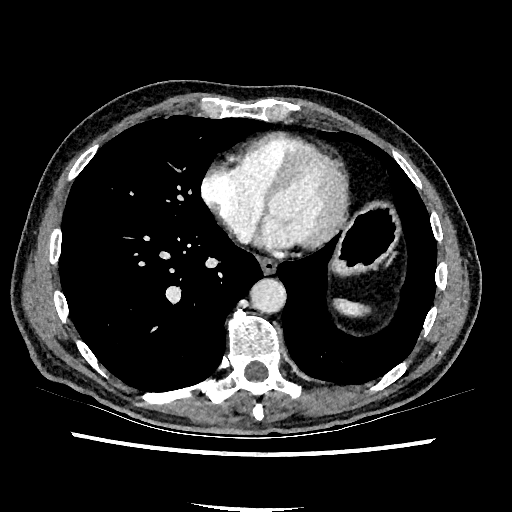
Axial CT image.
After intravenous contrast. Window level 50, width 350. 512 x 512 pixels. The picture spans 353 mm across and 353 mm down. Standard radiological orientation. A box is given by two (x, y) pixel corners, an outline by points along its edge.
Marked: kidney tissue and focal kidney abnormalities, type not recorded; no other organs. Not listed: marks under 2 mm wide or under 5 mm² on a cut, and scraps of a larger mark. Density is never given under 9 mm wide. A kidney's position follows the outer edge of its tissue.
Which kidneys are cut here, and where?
No kidney is on this slice, which lies roughly 6 cm above the level of the kidneys.
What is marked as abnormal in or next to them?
None.